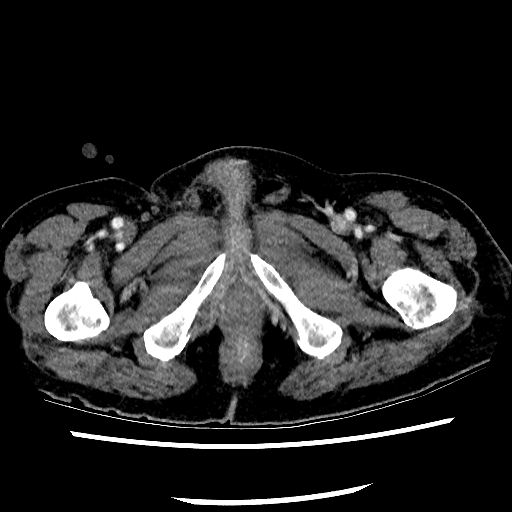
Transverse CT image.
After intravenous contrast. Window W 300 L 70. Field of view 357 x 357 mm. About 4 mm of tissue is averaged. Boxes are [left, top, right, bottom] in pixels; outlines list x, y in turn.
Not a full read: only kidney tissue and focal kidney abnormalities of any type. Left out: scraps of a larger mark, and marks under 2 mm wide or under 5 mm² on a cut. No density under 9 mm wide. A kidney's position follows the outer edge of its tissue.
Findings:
No kidney is on this slice, which lies about 16 cm below the level of the kidneys.